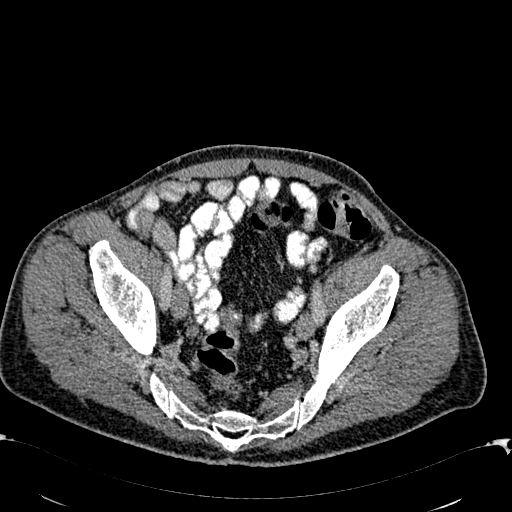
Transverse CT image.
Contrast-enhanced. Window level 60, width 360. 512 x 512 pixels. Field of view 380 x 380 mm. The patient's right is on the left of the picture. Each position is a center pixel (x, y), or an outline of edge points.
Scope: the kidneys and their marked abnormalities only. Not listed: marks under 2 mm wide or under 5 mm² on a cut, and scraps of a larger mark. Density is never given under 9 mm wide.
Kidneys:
The slice lies below the level of the kidneys, by roughly 5 cm; no kidney tissue is cut.